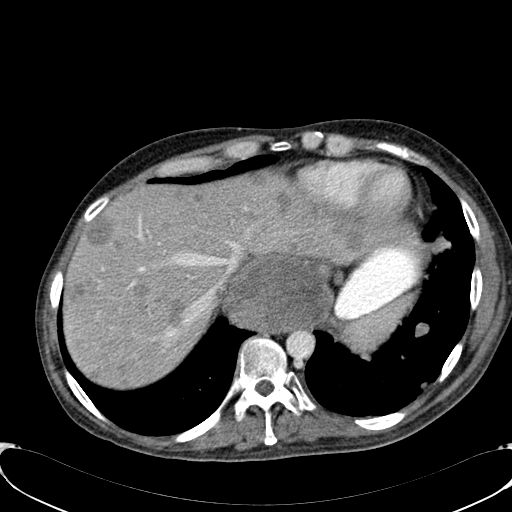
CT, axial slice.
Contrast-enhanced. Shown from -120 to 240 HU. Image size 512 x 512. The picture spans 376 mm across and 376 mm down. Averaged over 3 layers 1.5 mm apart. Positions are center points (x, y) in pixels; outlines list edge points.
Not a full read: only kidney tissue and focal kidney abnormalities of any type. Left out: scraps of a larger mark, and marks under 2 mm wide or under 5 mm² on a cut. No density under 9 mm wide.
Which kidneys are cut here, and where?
No kidney is on this slice, which lies about 6 cm above the level of the kidneys.
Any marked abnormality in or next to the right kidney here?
No.
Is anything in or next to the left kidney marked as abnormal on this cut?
No.